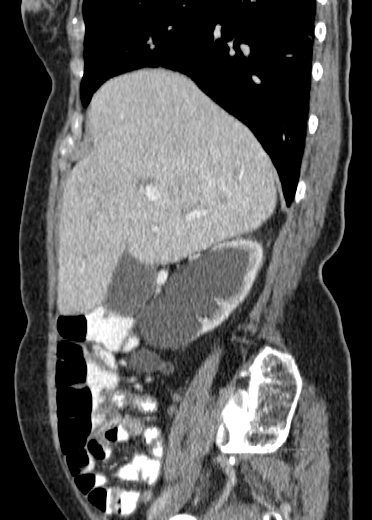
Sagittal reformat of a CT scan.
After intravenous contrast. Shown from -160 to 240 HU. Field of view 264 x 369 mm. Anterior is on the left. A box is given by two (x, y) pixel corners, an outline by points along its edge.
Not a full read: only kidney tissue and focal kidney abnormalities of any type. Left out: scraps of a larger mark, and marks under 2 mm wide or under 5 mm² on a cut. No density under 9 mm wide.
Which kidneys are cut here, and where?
Right kidney tissue: (196, 236)-(265, 337).
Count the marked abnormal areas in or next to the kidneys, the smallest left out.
None.
No focal abnormality is marked in the right kidney on this image.